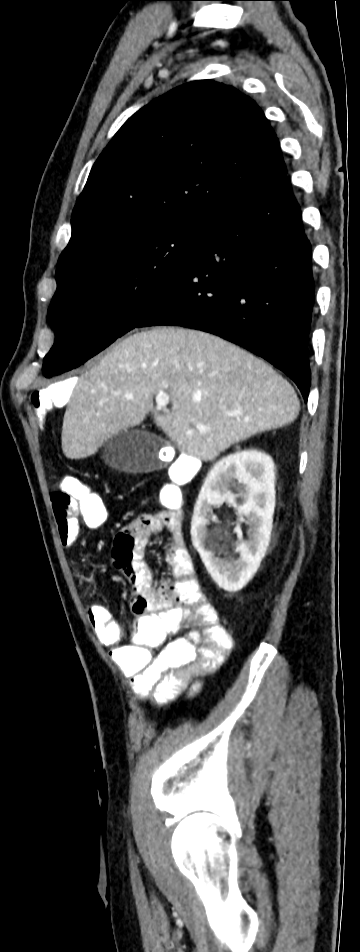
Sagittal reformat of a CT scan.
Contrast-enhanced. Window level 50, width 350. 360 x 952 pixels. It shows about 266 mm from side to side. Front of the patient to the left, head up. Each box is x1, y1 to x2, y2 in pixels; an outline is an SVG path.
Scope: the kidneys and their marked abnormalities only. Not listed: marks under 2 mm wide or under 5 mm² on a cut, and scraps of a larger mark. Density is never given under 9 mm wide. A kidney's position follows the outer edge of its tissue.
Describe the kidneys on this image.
Right kidney tissue: outline M247 449H256L269 455L274 463L276 502L273 512V532L270 537L268 552L262 559V562L257 572L241 590L235 593H229L227 591L220 589L215 584L205 569L200 555L193 546L191 536V519L200 489L203 485L208 472L212 467L216 462L225 456Z.
[{"finding": "lesion", "kidney": "right", "site": "interpolar region", "size": "9 mm", "location": "x1=234 y1=496 x2=248 y2=507"}]